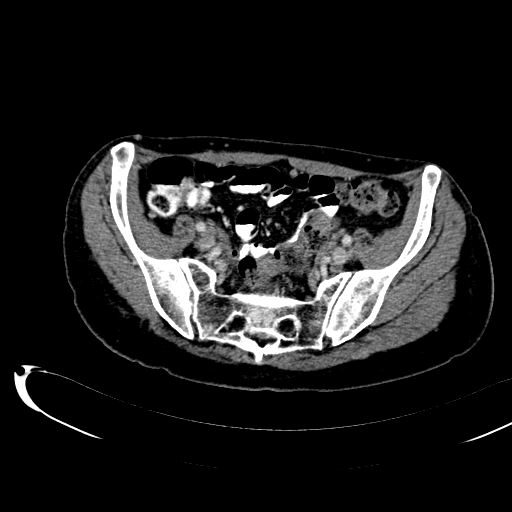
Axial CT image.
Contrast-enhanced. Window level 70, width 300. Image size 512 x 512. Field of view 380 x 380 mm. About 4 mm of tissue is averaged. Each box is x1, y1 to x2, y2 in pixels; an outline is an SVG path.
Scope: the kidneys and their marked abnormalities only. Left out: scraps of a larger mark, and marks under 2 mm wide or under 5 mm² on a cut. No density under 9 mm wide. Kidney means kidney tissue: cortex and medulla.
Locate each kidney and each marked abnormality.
No kidney is on this slice, which lies about 11 cm below the level of the kidneys.